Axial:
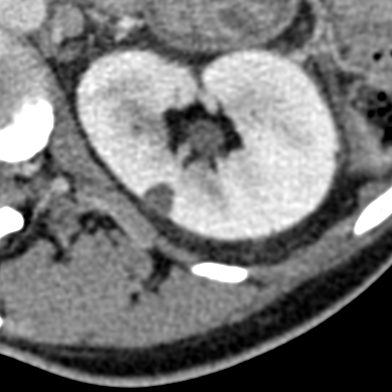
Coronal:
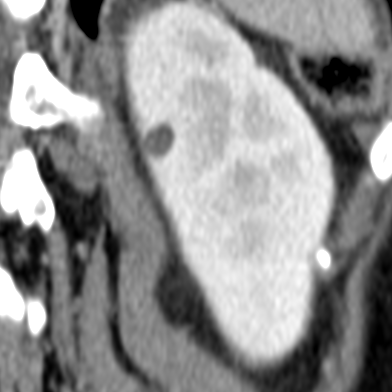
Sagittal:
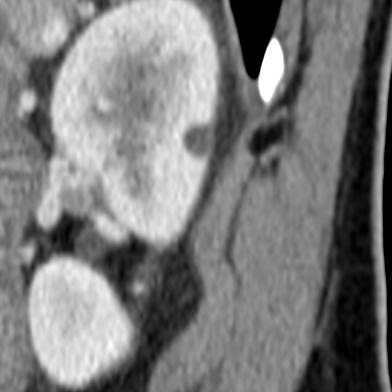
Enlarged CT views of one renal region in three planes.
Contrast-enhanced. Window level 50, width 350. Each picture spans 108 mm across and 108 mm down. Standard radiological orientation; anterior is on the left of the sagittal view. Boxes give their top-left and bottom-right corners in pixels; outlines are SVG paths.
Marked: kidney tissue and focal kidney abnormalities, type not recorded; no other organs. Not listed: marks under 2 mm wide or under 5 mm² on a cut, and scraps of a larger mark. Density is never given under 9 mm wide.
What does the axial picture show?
Left kidney tissue: outline M116 51L130 53L148 51L157 57L166 58L164 61L170 65L183 66L195 72V102L191 106H185L181 109H174L171 106L161 116L169 133L166 146L173 154H176L181 147L186 150L183 162L186 169L191 167L190 161L193 160L206 164L213 172L218 167L219 160L223 158L225 160L229 159L230 150L236 152L244 144L241 134L235 127V119L231 115L224 114L221 102L213 97L204 85V75L207 69L215 64L216 60L236 57L239 54H260L263 57H272L275 60L289 63L300 74H303L318 92L333 121V130L336 133V165L330 174V180L324 191L310 208V211L284 229L269 235H263L260 238H213L204 232L187 229L169 214L174 202L172 196L175 191L165 181L153 184L139 198L123 177L106 162L94 139L89 137L86 131V123L80 119L77 110V90L83 76H87L89 69L99 64L96 60H105L108 58V54H113Z.
[{"finding": "lesion", "kidney": "left", "site": "posteromedial part", "size": "10 by 10 mm", "density": "attenuation near 20 HU, near water density", "location": "x1=138 y1=179 x2=177 y2=220"}]
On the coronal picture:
Left kidney tissue: outline M177 3H194L232 26L238 38L265 71L278 83L288 87L289 93L298 102L313 125L318 142L327 157V168L330 174V213L322 228L315 251L311 256V272L315 278V284L310 292V305L302 327L293 343L279 355L264 362H252L239 349L221 316L199 284L192 263L187 256L181 234L169 213L163 190L151 163L153 160H163L167 156L174 138L172 128L168 123H161L152 129L144 130L143 117L138 109L134 94L135 88L127 67V52L135 37L143 31L147 24L164 13L170 5Z.
[{"finding": "lesion", "kidney": "left", "site": "medial part", "size": "11 by 9 mm", "location": "x1=140 y1=121 x2=176 y2=163"}]
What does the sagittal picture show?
Left kidney tissue: in two parts, outline M58 255L68 256L100 280L107 282L126 321L125 355L119 360L102 365L99 371L77 382L55 377L36 355V339L29 311L34 283L40 271Z and outline M137 0H193L192 6L195 12L209 27L217 54V71L213 87L210 120L191 125L183 136V145L189 155L197 161L206 160L203 174L195 191L194 199L182 219V224L174 238L168 243L138 237L129 230L114 213L103 178L97 172L89 171L78 162L71 160L65 150L57 143L53 132L54 87L57 76L63 70L69 53L90 25L106 14Z.
[{"finding": "lesion", "kidney": "left", "notes": "seen only at its margin on this cut", "location": "x1=126 y1=99 x2=153 y2=118"},
{"finding": "lesion", "kidney": "left", "site": "posterior part", "size": "11 by 9 mm", "location": "x1=181 y1=121 x2=218 y2=163"}]
Axial x1=138 y1=179 x2=177 y2=220, coronal x1=140 y1=121 x2=176 y2=163 and sagittal x1=181 y1=121 x2=218 y2=163 show the same lesion: left kidney, posteromedial part, at the junction of the middle third and upper third, transverse 10 mm, AP 10 mm, craniocaudal 10 mm.